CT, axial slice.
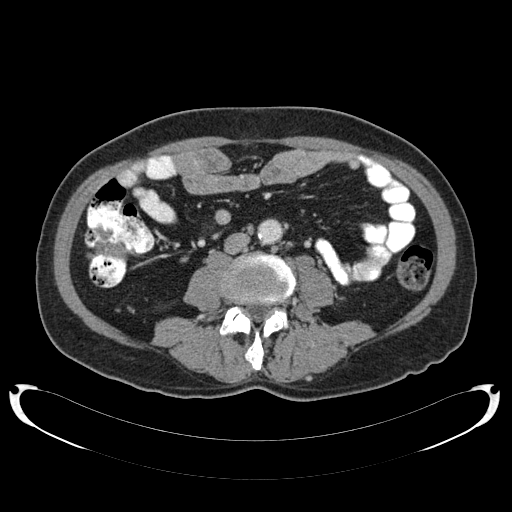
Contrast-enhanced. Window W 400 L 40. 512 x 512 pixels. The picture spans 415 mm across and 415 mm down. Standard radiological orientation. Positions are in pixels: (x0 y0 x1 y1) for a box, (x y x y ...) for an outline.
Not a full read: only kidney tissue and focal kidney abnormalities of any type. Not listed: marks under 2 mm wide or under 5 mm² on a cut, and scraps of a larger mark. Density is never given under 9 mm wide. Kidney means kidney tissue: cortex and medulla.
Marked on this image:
The slice lies below the level of the kidneys, by less than 3 cm; no kidney tissue is cut.